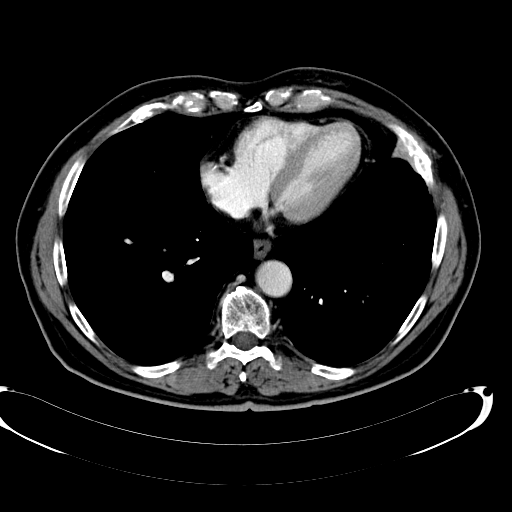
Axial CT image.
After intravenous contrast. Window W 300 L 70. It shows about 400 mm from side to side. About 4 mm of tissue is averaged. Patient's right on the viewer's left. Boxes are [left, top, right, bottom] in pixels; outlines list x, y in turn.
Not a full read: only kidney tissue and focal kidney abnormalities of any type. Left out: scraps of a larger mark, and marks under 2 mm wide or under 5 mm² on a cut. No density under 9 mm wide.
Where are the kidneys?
The slice lies above the level of the kidney, by roughly 10 cm; no kidney tissue is cut.
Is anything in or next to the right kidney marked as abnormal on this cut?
No.
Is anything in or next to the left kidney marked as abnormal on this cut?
No.